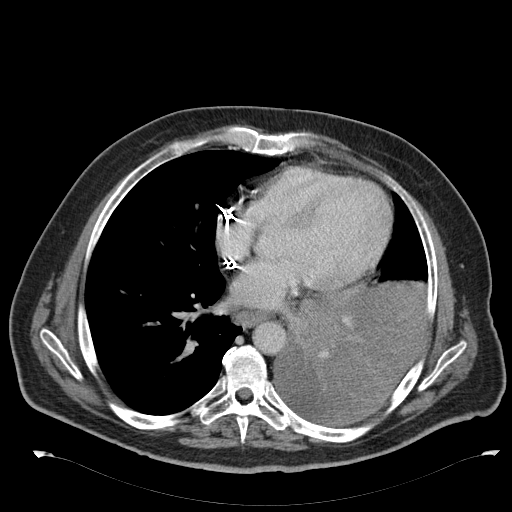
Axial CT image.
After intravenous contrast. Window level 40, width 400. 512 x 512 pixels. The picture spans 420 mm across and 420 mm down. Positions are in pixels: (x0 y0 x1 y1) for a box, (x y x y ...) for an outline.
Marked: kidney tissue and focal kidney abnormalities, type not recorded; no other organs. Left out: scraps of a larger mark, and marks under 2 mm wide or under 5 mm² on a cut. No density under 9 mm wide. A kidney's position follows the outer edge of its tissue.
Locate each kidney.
The slice lies above the level of the kidneys, by about 13 cm; no kidney tissue is cut.
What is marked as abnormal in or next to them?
None.